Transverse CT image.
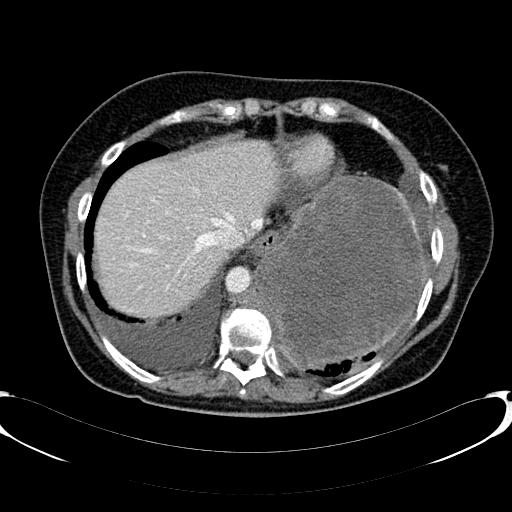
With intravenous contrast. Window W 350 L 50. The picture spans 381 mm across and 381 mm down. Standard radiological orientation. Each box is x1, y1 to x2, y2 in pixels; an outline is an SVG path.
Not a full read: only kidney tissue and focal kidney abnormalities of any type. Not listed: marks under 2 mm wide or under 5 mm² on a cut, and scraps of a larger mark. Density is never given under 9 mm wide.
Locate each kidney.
This slice is about 3 cm above the level of the kidneys and shows no kidney.
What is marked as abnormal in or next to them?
None.